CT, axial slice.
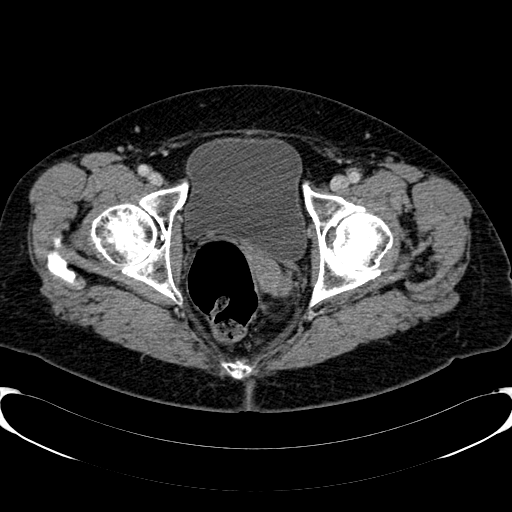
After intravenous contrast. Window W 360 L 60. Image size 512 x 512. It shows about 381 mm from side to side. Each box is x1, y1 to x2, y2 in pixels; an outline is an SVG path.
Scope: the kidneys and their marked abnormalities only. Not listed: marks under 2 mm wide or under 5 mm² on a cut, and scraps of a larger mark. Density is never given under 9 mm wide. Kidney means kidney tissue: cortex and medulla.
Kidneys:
This slice is about 13 cm below the level of the kidneys and shows no kidney.